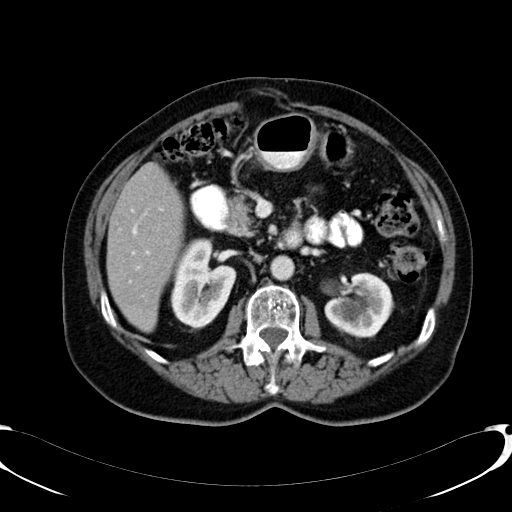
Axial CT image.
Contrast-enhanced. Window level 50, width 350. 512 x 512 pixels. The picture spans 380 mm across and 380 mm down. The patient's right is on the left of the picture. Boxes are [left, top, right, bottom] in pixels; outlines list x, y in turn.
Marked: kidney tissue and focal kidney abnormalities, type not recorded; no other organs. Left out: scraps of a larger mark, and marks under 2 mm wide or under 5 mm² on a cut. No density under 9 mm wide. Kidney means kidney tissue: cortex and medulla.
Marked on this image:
Right kidney tissue: outline [194, 240, 205, 240, 211, 244, 211, 254, 209, 261, 206, 265, 206, 268, 208, 270, 214, 270, 217, 267, 228, 266, 233, 267, 236, 272, 235, 282, 232, 286, 227, 301, 220, 313, 209, 325, 199, 328, 192, 327, 190, 325, 185, 325, 186, 324, 177, 317, 172, 306, 172, 296, 179, 263, 186, 251, 187, 246]. Left kidney tissue: outline [362, 272, 371, 273, 372, 275, 375, 275, 383, 280, 387, 284, 389, 290, 391, 291, 392, 296, 391, 314, 389, 315, 384, 325, 381, 327, 381, 329, 373, 337, 356, 337, 355, 335, 345, 333, 344, 331, 335, 327, 329, 321, 329, 319, 326, 317, 325, 311, 325, 307, 330, 300, 335, 298, 346, 298, 347, 301, 344, 303, 342, 307, 342, 311, 345, 320, 351, 322, 355, 321, 361, 314, 364, 313, 365, 306, 362, 301, 364, 299, 364, 296, 361, 295, 361, 292, 352, 283, 352, 276]; the slice crosses its interpolar region.
The left kidney has an abnormality of 17 mm, medial part, at [341, 298, 365, 323]; average density 15 HU, close to water in density, hypodense to the adjacent parenchyma (100 HU).